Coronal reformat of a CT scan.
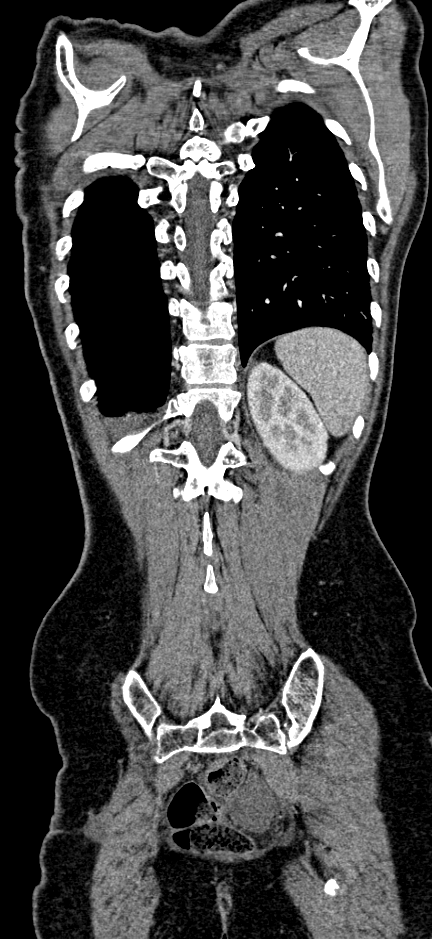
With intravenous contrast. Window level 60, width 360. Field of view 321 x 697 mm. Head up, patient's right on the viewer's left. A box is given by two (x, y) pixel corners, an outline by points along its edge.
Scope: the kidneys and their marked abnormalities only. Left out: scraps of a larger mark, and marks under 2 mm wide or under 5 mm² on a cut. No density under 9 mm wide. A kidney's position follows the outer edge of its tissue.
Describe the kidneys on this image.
The right kidney is not seen on this cut. The left renal parenchyma is at (245, 359)-(331, 474).
The left kidney shows no marked abnormality here.